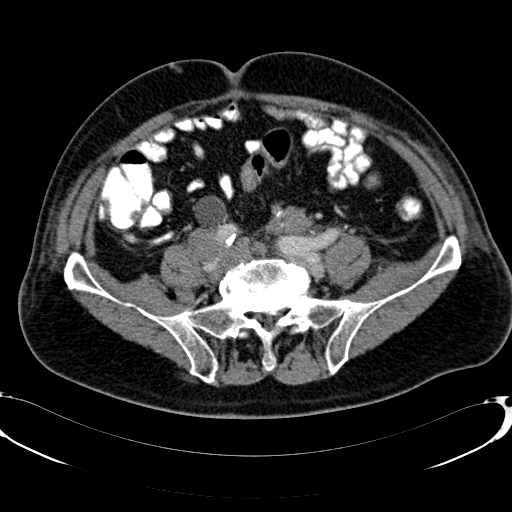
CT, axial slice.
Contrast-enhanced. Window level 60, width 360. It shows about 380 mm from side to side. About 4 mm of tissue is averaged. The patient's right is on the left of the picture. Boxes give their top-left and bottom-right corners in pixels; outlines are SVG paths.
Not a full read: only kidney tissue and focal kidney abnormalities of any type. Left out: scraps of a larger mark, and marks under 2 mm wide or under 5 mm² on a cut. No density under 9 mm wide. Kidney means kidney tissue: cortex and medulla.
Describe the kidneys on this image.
No kidney is on this slice, which lies roughly 6 cm below the level of the kidneys.